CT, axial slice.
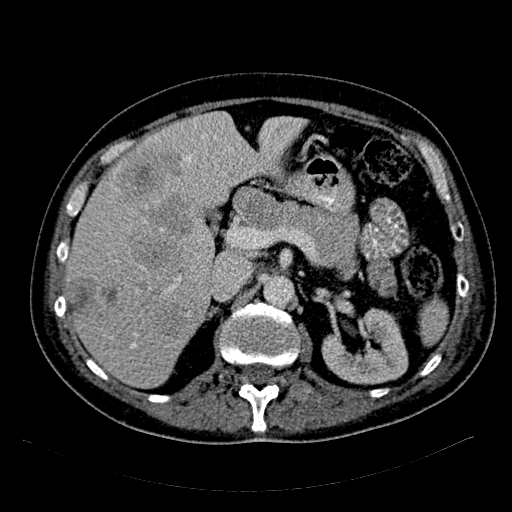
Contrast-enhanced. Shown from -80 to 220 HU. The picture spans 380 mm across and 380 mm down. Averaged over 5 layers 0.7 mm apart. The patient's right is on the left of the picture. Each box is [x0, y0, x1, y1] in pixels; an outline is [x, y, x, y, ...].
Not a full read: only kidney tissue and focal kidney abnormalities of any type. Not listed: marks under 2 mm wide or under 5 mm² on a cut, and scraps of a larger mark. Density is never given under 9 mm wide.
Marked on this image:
No right kidney on this image. The left renal parenchyma is at [321, 305, 411, 387]; the slice crosses its middle third.
The left kidney shows no marked focal abnormality here.